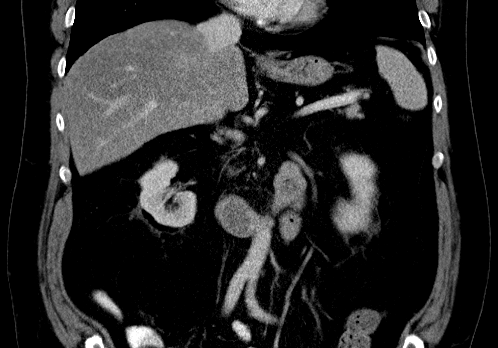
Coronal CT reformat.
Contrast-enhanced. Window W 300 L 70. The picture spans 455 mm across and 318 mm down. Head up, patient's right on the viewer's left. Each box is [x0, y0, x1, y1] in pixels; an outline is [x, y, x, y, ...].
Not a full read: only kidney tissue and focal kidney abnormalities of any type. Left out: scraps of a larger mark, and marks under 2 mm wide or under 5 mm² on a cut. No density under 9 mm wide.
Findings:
Right kidney tissue: outline [165, 161, 176, 162, 178, 171, 170, 181, 169, 188, 175, 189, 178, 192, 193, 192, 197, 198, 196, 214, 193, 220, 185, 226, 178, 228, 159, 224, 142, 208, 140, 204, 140, 185, 142, 177, 156, 165]. Left kidney tissue: outline [348, 155, 361, 155, 376, 167, 374, 189, 377, 192, 377, 198, 374, 201, 374, 210, 370, 216, 369, 226, 364, 231, 361, 231, 357, 234, 338, 233, 337, 212, 335, 210, 335, 207, 338, 204, 338, 200, 349, 200, 352, 197, 352, 192, 354, 189, 341, 168, 342, 160, 345, 156].
No lesion is recorded in either kidney on this cut.